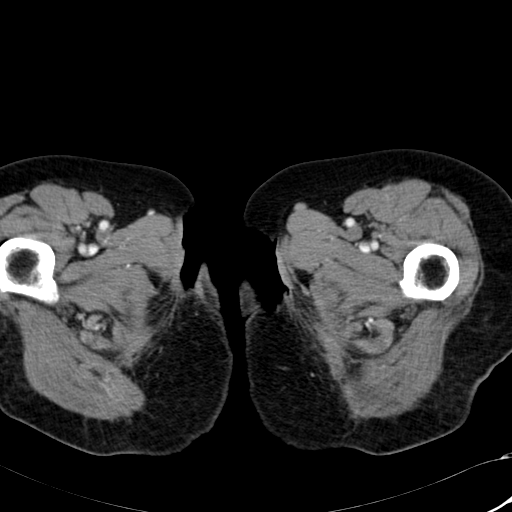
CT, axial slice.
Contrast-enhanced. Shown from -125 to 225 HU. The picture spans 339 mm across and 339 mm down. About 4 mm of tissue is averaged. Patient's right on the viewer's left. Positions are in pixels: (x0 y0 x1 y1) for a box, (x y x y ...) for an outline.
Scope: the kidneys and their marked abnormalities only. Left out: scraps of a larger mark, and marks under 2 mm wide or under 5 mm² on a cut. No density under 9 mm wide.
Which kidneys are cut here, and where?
The slice lies below the level of the kidney, by roughly 24 cm; no kidney tissue is cut.
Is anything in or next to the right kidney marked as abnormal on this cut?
No.
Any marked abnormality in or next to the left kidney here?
No.